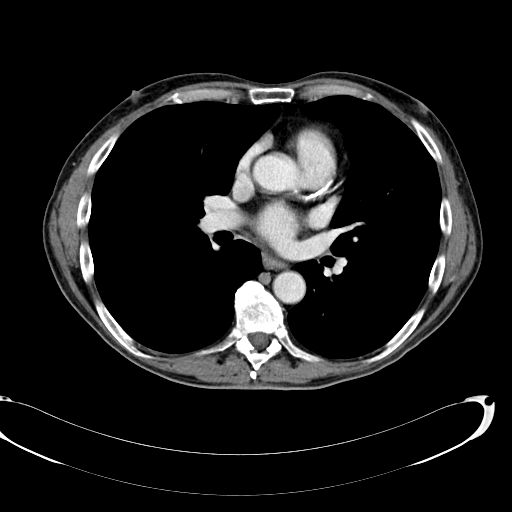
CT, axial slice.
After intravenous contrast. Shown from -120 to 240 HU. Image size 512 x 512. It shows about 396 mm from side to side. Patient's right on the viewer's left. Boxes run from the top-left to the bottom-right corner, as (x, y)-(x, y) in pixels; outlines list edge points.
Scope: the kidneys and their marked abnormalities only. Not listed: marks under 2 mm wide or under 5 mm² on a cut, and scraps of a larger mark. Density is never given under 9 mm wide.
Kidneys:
No kidney is on this slice, which lies roughly 12 cm above the level of the kidney.